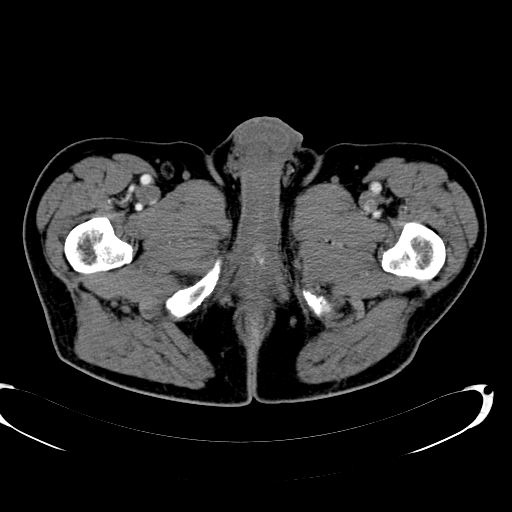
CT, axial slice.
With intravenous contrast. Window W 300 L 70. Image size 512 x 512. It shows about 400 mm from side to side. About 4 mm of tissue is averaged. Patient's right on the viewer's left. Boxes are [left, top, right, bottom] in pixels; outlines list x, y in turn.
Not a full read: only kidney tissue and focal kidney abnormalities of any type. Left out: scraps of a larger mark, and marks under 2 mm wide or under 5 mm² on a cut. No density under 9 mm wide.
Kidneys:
The slice lies below the level of the kidney, by roughly 24 cm; no kidney tissue is cut.